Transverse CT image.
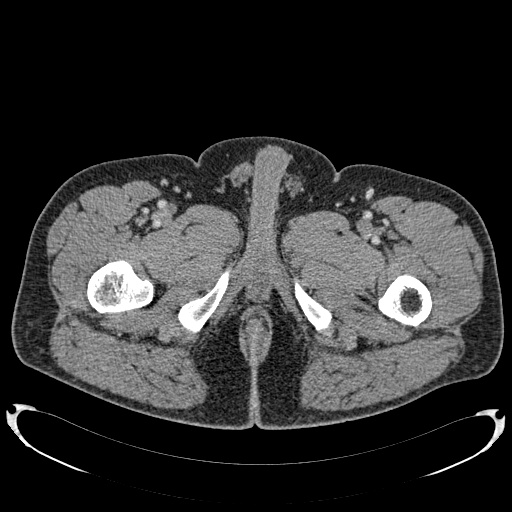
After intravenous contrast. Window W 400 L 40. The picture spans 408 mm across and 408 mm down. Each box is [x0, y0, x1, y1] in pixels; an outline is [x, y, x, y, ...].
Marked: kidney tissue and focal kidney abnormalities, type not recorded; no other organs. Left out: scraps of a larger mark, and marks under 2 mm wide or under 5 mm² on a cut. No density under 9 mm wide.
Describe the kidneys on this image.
The slice lies below the level of the kidneys, by about 21 cm; no kidney tissue is cut.